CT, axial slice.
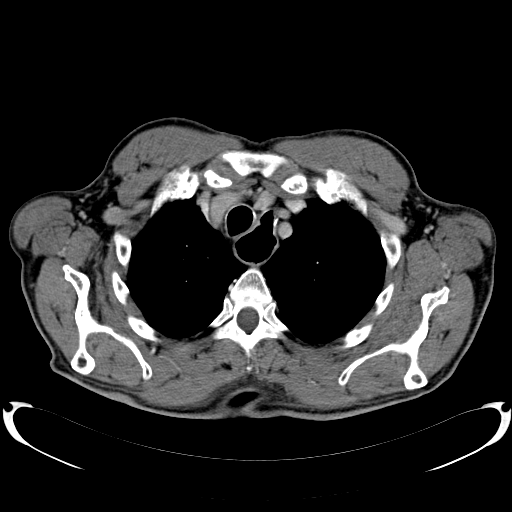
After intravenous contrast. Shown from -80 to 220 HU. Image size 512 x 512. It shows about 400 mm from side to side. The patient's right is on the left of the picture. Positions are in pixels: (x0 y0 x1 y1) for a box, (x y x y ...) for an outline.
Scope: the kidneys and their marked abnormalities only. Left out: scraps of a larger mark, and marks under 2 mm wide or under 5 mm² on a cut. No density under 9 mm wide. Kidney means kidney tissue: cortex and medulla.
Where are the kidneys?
The slice lies above the level of the kidneys, by about 18 cm; no kidney tissue is cut.
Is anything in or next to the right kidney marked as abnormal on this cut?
No.
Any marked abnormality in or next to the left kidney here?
No.